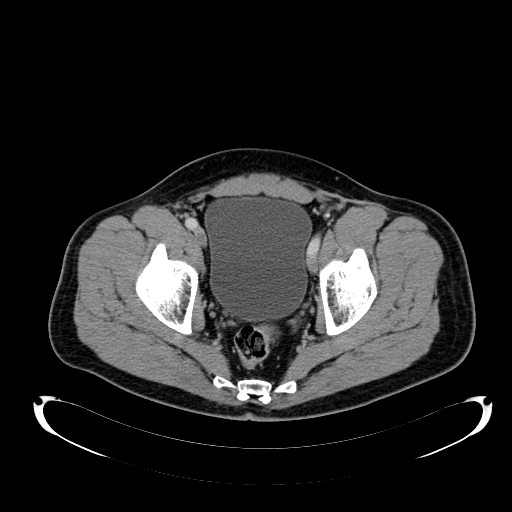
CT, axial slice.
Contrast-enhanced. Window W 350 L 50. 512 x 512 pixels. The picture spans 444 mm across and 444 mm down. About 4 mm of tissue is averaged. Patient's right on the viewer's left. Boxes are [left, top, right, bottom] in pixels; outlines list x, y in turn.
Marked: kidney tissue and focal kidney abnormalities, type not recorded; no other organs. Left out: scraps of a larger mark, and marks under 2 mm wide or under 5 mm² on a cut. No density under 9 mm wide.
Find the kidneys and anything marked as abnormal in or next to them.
The slice lies below the level of the kidneys, by roughly 14 cm; no kidney tissue is cut.